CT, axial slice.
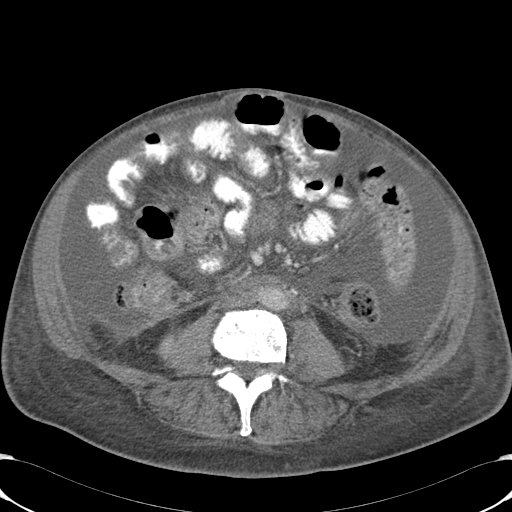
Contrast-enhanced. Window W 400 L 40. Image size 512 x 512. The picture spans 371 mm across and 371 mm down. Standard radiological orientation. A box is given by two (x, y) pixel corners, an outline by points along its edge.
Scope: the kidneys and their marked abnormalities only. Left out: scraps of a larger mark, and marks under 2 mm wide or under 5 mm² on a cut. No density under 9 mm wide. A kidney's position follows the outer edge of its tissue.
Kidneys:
Right kidney tissue: outline (178, 327) (186, 328) (186, 333) (184, 338) (181, 340) (181, 342) (179, 343) (177, 349) (171, 354) (171, 356) (169, 356) (167, 359) (164, 359) (157, 352) (157, 348) (159, 347) (161, 339) (165, 337) (167, 334) (169, 334) (171, 331) (176, 330); the slice crosses its lower pole. No left kidney on this image.
No abnormality is recorded in the right kidney on this cut.